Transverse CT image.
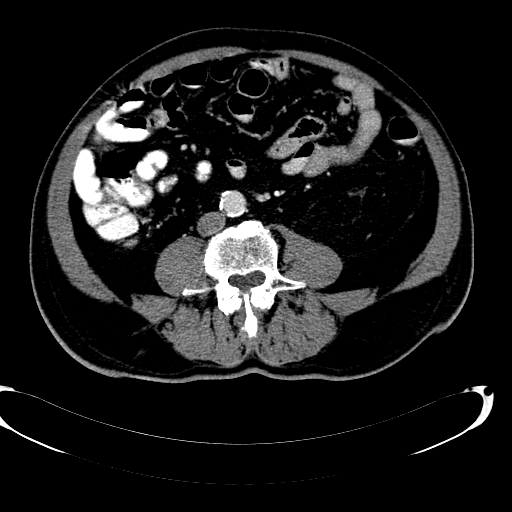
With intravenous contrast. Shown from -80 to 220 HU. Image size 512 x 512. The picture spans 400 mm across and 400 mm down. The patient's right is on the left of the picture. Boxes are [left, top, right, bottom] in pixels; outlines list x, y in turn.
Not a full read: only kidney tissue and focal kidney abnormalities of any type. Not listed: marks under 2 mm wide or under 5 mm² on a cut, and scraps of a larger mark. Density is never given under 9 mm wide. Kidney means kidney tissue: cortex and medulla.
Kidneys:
No kidney is on this slice, which lies less than 3 cm below the level of the kidney.